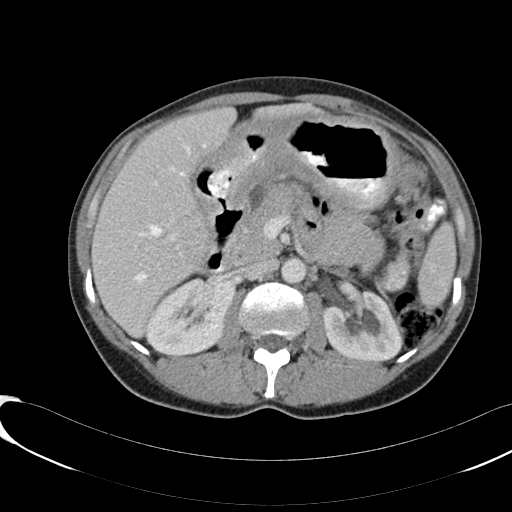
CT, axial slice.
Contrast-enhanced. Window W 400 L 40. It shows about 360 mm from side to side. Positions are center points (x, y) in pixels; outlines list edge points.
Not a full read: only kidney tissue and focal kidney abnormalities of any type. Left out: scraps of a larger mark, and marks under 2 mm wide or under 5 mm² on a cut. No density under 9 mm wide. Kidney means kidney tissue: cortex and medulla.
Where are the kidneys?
Right kidney tissue: outline (196, 279) (203, 280) (206, 283) (222, 279) (225, 281) (231, 281) (235, 285) (232, 304) (229, 304) (229, 309) (226, 312) (225, 320) (223, 321) (222, 334) (220, 335) (218, 343) (207, 348) (206, 350) (200, 351) (199, 353) (183, 355) (164, 354) (156, 350) (149, 343) (148, 338) (146, 337) (146, 329) (148, 328) (152, 314) (154, 313) (156, 307) (162, 302) (162, 300) (165, 297) (173, 293) (183, 284) (191, 282) (192, 280); the slice crosses its middle third. Left kidney tissue: outline (366, 292) (374, 293) (384, 300) (388, 305) (393, 315) (396, 327) (400, 332) (400, 351) (393, 358) (381, 362) (360, 361) (357, 359) (348, 358) (340, 354) (331, 345) (323, 321) (324, 309) (329, 308) (331, 306) (337, 306) (344, 311) (344, 319) (354, 333) (360, 331) (376, 332) (380, 328) (380, 325) (377, 321) (377, 318) (374, 314) (364, 309) (360, 302) (360, 298) (363, 293), at the level of its middle third.
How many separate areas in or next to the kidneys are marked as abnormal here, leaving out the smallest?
None to list on this cut.
The left kidney shows no marked lesion here.